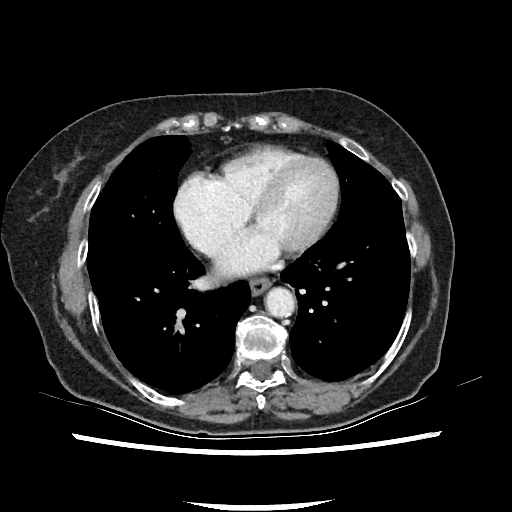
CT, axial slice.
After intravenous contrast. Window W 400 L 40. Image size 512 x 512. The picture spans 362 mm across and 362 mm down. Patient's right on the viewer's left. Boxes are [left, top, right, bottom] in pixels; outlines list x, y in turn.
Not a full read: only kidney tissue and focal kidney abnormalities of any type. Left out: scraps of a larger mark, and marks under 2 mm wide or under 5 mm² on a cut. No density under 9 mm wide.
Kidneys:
The slice lies above the level of the kidneys, by about 9 cm; no kidney tissue is cut.